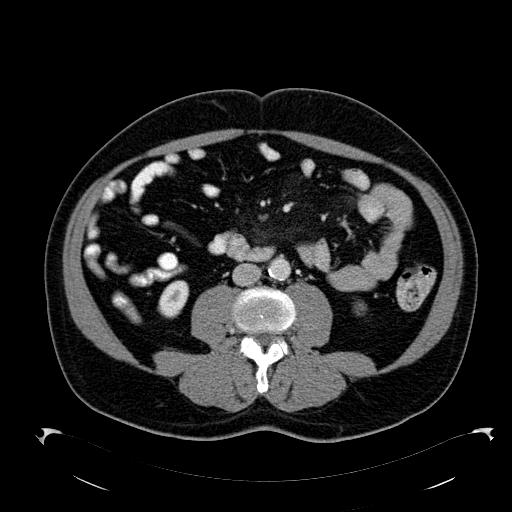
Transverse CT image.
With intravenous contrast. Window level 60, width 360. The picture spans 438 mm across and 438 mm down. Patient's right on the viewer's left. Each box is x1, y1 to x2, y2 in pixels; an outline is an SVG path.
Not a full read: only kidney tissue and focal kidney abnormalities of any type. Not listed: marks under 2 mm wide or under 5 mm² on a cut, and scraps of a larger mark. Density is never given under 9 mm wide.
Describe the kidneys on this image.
Right kidney tissue: outline M178 282H184L187 283L188 285L187 300L179 313L175 316H169L160 311V300L166 289L174 283Z, at the level of its lower pole. Left kidney tissue: x1=354 y1=300 x2=368 y2=318.
No focal abnormality is marked in either kidney on this image.